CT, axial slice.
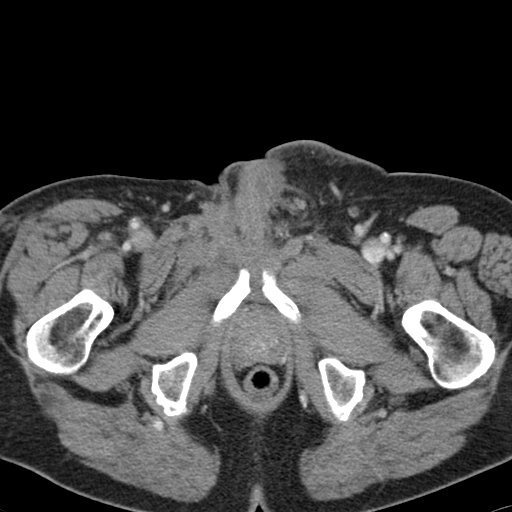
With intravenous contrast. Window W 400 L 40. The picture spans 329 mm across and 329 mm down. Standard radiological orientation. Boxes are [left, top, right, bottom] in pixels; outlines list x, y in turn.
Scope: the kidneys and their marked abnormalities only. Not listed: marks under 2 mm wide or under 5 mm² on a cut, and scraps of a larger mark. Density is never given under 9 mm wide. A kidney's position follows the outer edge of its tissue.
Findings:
This slice is about 19 cm below the level of the kidneys and shows no kidney.